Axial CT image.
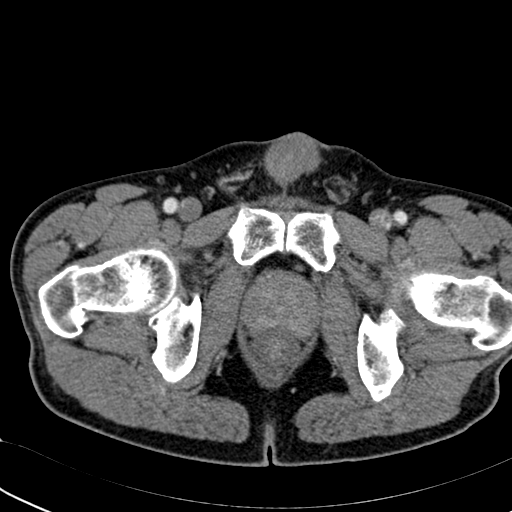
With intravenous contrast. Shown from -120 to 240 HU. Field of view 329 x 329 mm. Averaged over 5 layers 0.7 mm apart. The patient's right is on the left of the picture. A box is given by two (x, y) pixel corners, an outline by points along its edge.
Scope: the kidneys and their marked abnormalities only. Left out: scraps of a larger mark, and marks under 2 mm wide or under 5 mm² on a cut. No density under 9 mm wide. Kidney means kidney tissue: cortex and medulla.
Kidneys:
No kidney is on this slice, which lies roughly 20 cm below the level of the kidney.